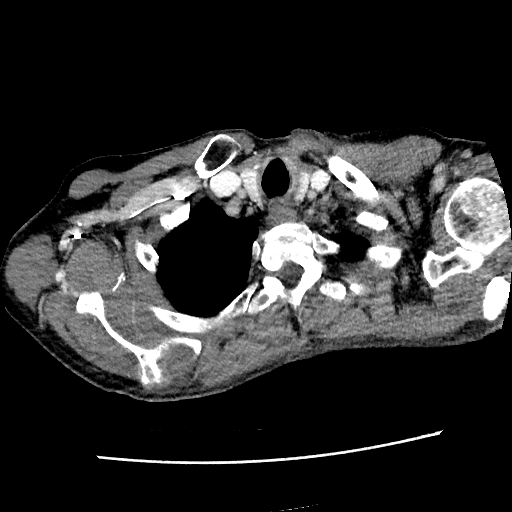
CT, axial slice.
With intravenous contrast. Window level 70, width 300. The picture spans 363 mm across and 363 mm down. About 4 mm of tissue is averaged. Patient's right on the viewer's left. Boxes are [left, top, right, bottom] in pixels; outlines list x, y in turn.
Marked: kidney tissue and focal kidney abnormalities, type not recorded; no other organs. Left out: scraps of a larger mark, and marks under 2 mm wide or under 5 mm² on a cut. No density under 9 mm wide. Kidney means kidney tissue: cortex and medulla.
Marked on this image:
This slice is roughly 21 cm above the level of the kidneys and shows no kidney.